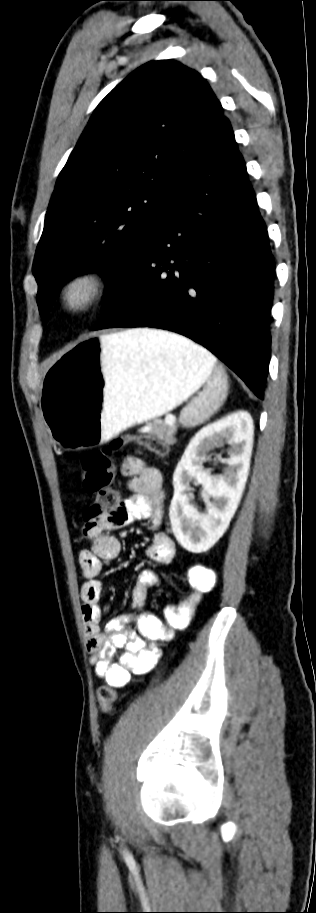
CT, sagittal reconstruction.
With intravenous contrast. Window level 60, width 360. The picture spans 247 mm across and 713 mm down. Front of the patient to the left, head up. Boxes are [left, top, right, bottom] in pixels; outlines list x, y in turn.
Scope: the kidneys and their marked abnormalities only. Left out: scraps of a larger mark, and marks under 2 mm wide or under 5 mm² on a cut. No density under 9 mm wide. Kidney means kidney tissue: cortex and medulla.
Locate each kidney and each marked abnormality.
The left renal parenchyma is at [168, 409, 256, 555].
The left kidney shows no marked abnormality here.